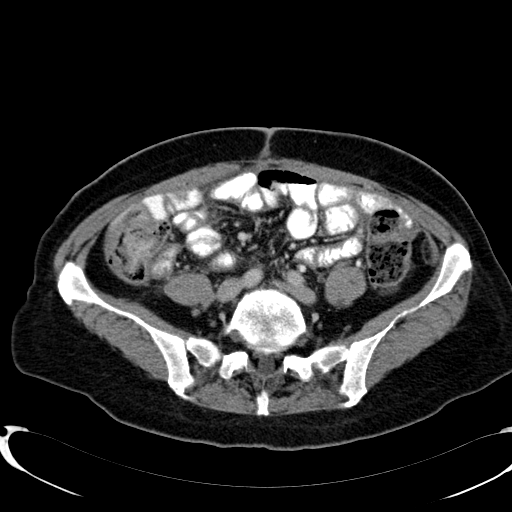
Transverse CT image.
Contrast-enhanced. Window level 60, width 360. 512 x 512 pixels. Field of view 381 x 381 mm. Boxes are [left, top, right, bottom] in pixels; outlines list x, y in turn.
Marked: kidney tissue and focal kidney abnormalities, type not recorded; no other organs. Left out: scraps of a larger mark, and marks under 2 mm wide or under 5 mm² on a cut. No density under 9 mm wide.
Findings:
This slice is about 4 cm below the level of the kidneys and shows no kidney.